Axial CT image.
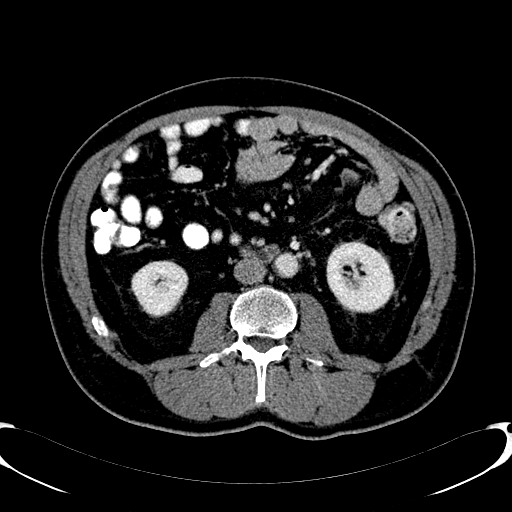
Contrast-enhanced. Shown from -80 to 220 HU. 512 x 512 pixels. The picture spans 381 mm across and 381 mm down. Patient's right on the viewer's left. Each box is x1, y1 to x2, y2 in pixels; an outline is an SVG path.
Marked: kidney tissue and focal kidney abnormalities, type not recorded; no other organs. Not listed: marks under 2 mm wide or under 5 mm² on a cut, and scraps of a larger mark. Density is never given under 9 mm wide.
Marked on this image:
Right kidney tissue: outline M159 261H168L175 263L185 271L188 277L187 288L185 289L183 296L180 298L179 304L172 312L166 314L165 316H155L154 314L149 313L147 310H145L144 307L141 305L140 301L138 300L136 293L133 289L134 275L142 267L148 265L149 263Z; the slice crosses its lower pole. Left kidney tissue: outline M352 242L363 243L364 245H367L372 249L378 251L386 259L388 265L390 266L393 272L395 281L394 292L386 304L381 306L374 312H356L355 310L347 308L346 306L341 304L339 299L332 292L331 287L328 284L327 265L329 255L336 247L344 245L345 243Z, cut through its lower pole.
No abnormality is recorded in either kidney on this cut.